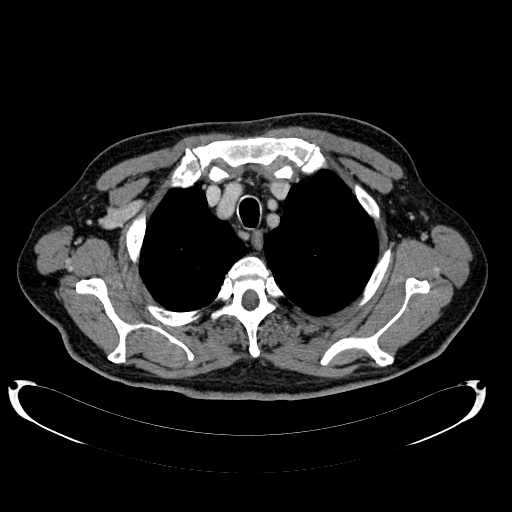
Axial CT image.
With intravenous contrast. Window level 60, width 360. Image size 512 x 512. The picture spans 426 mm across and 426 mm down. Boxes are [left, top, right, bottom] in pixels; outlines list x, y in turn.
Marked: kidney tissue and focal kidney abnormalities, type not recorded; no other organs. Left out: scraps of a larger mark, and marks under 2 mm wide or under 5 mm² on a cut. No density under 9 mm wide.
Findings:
No kidney is on this slice, which lies roughly 24 cm above the level of the kidneys.